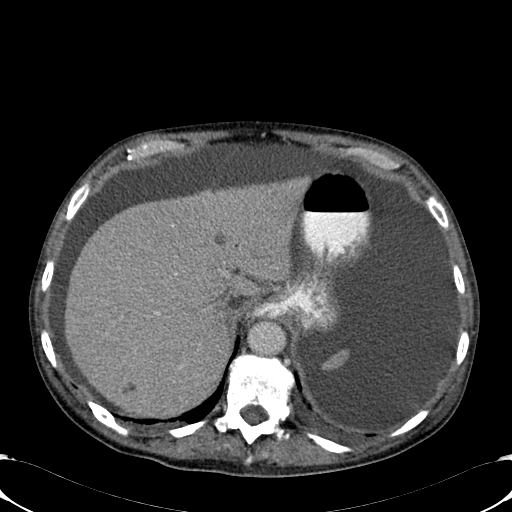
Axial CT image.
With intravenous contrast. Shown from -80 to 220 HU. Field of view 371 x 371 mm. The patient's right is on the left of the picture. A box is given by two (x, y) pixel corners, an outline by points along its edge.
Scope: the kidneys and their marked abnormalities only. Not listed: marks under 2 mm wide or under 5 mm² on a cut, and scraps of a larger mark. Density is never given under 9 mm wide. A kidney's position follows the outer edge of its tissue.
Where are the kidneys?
The slice lies above the level of the kidneys, by roughly 6 cm; no kidney tissue is cut.
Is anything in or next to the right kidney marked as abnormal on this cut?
No.
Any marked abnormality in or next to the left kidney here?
No.